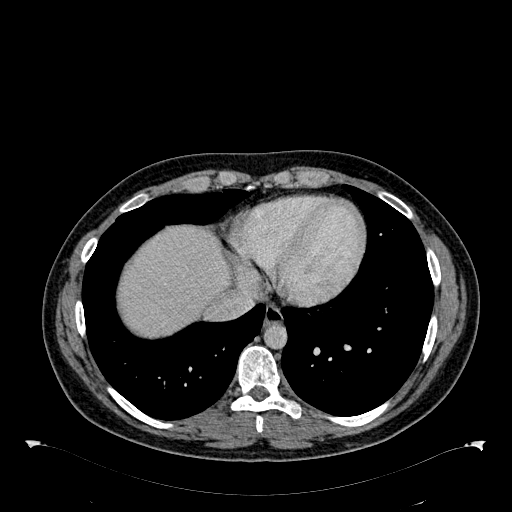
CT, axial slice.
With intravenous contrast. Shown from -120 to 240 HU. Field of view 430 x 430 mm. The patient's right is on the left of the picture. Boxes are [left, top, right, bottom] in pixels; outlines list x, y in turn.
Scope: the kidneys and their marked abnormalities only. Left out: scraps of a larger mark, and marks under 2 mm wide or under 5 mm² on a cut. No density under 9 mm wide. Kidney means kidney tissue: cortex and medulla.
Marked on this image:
No kidney is on this slice, which lies roughly 8 cm above the level of the kidneys.